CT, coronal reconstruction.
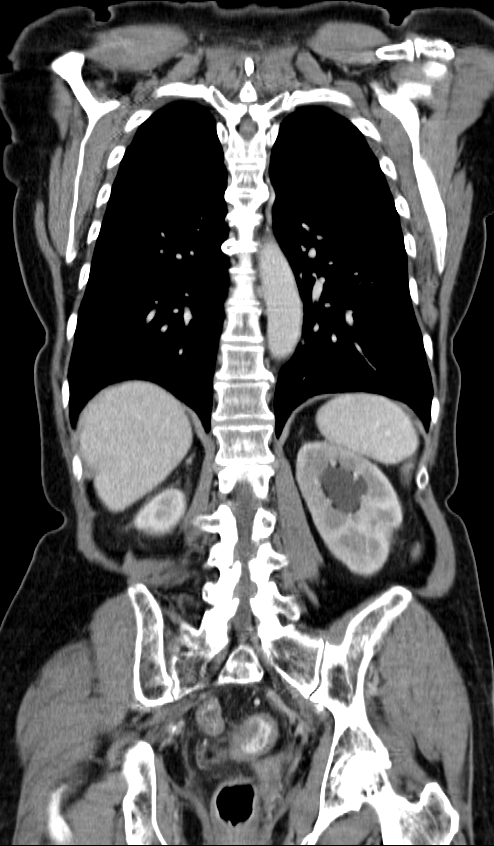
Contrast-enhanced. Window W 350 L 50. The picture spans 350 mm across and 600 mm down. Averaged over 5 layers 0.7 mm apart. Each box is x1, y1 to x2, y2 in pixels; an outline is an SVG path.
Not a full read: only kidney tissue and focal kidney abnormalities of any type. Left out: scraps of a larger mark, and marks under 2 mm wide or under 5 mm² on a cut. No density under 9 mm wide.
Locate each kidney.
Right kidney tissue: outline M169 488L178 489L183 493L185 498V509L181 513L179 519L176 522L175 528L165 531L160 535H152L138 526L139 524L137 521V515L146 506L148 502L164 490Z. Left kidney tissue: outline M306 442H326L332 446L353 451L355 455H362L363 457L374 463L383 472L394 490L396 497L400 502L403 513V522L392 537L390 553L387 560L382 569L376 574L372 576H361L353 573L345 565L336 559L319 534L310 511L303 499L300 487L295 477L298 451Z.
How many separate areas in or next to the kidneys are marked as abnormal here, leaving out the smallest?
None.
No focal abnormality is recorded in either kidney on this cut.